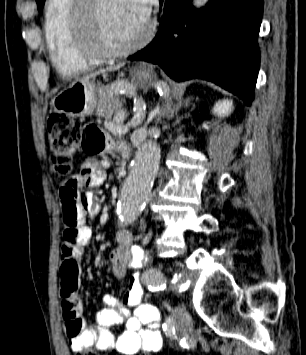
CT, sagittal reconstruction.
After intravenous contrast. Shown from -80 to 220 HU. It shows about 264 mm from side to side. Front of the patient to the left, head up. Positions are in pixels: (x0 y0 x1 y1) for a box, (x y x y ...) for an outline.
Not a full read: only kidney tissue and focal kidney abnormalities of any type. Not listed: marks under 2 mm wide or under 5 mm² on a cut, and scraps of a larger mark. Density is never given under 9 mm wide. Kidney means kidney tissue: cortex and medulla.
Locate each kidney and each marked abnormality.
Left kidney tissue: outline (218 99 230 99 232 103 233 110 230 115 227 117 219 117 218 118 212 113 213 106).
The left kidney shows no marked lesion here.